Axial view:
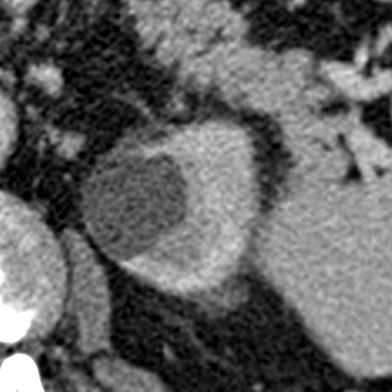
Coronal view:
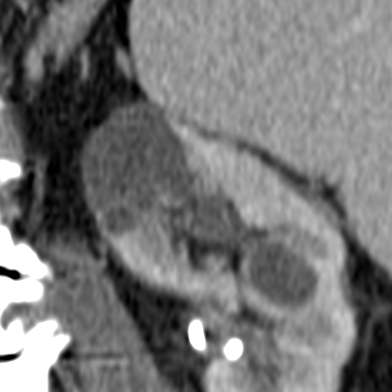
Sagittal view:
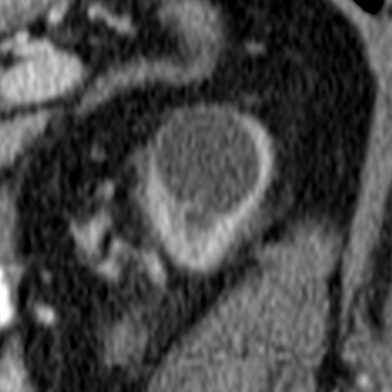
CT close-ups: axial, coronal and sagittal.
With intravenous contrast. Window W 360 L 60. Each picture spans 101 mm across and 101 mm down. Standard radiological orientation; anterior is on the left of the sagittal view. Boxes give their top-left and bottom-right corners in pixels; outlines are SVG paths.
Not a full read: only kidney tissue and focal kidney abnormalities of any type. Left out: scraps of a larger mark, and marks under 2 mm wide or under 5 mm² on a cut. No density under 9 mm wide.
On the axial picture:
Left kidney tissue: outline M211 114L223 115L246 128L254 136V146L257 149V167L254 170V186L257 189L254 197V240L243 272L221 291L223 295L233 296L232 302H215L212 299H183L176 295L158 292L144 285L138 279L124 275L105 259L107 253L118 258L127 259L149 251L187 216V177L177 163L162 155H147L134 148L129 151H119V147L128 138L142 134L157 125L191 121Z, cut through its upper pole.
[{"finding": "abnormality", "kidney": "left", "site": "medial part", "size": "29 x 27 mm", "density": "average density 0 HU, close to water in density, darker than the nearby kidney tissue (about 95 HU)", "location": "x1=81 y1=146 x2=189 y2=261"}]
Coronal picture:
Left kidney tissue: outline M171 111L190 125L198 126L212 136L222 138L236 148L246 150L285 178L311 207L320 213L337 215L338 221L345 228L351 243L346 267L351 279V298L358 315L361 339L355 349L354 359L340 391H202L207 363L211 359H242L248 384L256 389L266 390L274 384L273 351L265 337L254 333L256 327L253 314L238 302L222 295H204L183 288L176 290L150 288L138 282L102 251L100 235L93 217L94 211L105 216L104 222L115 233L130 230L135 223L136 216L144 212L175 185L191 184L196 181L183 146L172 128Z (partly outside the picture).
[{"finding": "abnormality", "kidney": "left", "site": "medial upper pole", "size": "35 x 30 mm", "location": "x1=81 y1=100 x2=198 y2=236"},
{"finding": "abnormality", "kidney": "left", "site": "lateral part", "size": "20 x 16 mm", "location": "x1=244 y1=240 x2=318 y2=310"}]
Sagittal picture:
Left kidney tissue: outline M246 112L263 121L269 131L278 156V181L265 207V222L242 241L221 270L204 276L195 275L183 270L144 229L142 223L144 181L135 151L143 144L147 143L150 146L151 163L170 197L179 205L185 215L184 222L196 229L206 228L210 214L227 213L240 206L258 176V160L245 123L241 117Z.
[{"finding": "abnormality", "kidney": "left", "size": "34 x 29 mm", "location": "x1=147 y1=100 x2=261 y2=232"}]
Axial x1=81 y1=146 x2=189 y2=261, coronal x1=81 y1=100 x2=198 y2=236 and sagittal x1=147 y1=100 x2=261 y2=232 show the same abnormality: left kidney, medial upper pole, 29 x 29 x 34 mm (transverse x AP x craniocaudal).